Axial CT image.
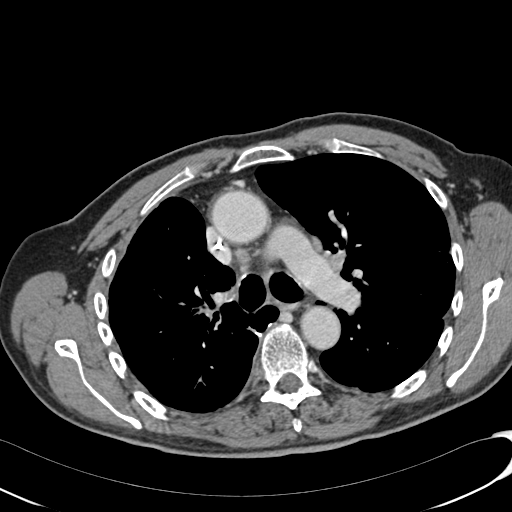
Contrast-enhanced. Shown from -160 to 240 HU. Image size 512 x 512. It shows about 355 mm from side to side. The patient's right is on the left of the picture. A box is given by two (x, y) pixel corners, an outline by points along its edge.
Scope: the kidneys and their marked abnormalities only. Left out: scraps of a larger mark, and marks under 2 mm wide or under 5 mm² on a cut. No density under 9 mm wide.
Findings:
No kidney is on this slice, which lies about 16 cm above the level of the kidneys.